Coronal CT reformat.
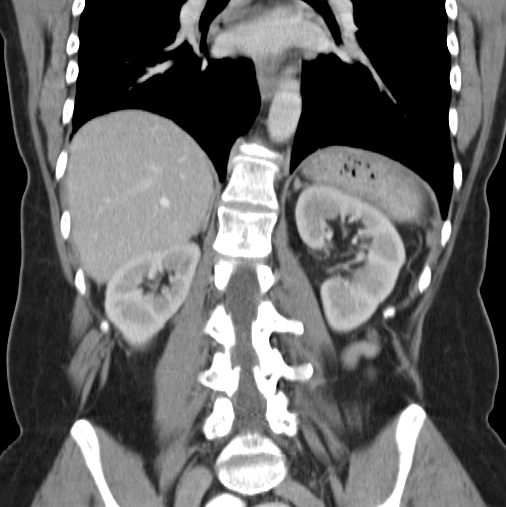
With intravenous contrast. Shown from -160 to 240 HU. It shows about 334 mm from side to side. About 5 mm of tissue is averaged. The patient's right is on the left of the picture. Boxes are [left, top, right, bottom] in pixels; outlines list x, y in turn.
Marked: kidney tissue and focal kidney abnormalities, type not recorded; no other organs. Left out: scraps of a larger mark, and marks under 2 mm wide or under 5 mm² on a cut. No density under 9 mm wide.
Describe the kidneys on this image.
The right renal parenchyma is at [103, 241, 202, 352]. Left kidney [293, 184, 407, 334].
No focal abnormality is marked in either kidney on this image.